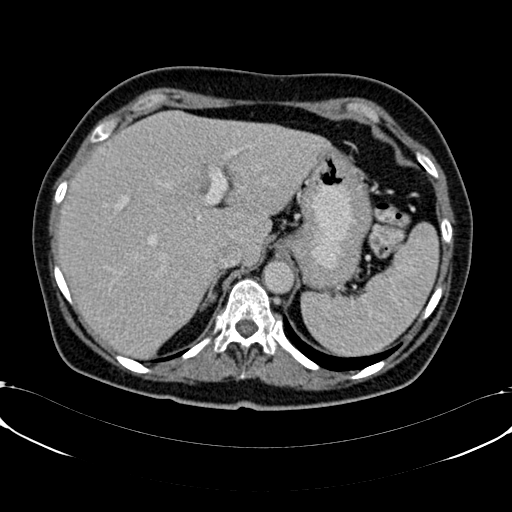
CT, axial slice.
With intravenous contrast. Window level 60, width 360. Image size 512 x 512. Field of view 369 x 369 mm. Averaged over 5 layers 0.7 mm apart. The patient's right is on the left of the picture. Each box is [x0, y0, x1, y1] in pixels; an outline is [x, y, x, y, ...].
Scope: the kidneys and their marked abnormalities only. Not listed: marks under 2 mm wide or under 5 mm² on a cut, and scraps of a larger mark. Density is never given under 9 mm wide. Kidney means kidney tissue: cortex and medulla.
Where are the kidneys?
This slice is less than 3 cm above the level of the kidneys and shows no kidney.
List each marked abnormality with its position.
None.